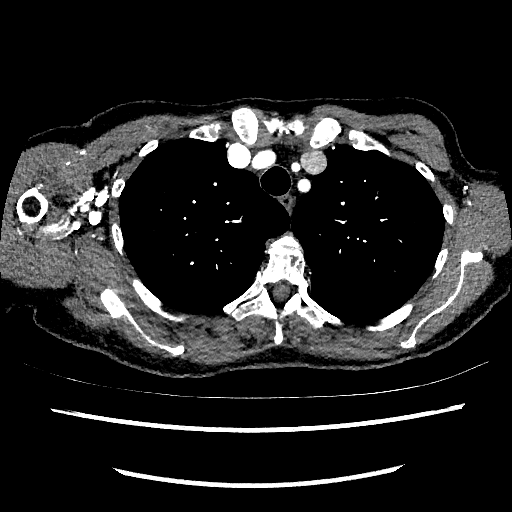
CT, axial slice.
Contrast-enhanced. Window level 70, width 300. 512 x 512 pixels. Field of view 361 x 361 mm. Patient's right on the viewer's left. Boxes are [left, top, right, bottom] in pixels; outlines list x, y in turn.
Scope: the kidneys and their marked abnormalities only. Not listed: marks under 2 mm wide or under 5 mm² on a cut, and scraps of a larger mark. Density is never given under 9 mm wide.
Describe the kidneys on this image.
No kidney is on this slice, which lies about 18 cm above the level of the kidneys.